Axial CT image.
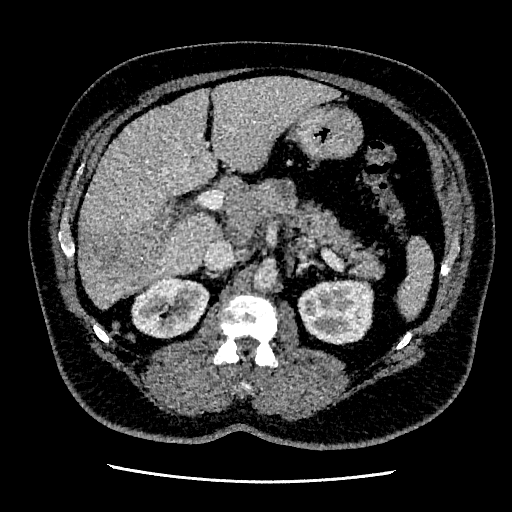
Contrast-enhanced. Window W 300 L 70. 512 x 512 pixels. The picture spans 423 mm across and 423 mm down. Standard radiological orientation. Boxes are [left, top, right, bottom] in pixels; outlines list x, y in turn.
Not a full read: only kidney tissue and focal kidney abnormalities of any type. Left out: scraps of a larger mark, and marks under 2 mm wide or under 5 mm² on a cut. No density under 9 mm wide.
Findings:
Right kidney [130, 277, 211, 340]; the slice crosses its upper pole. The left renal parenchyma is at [296, 279, 376, 347], cut through its upper pole.
No lesion is recorded in either kidney on this cut.